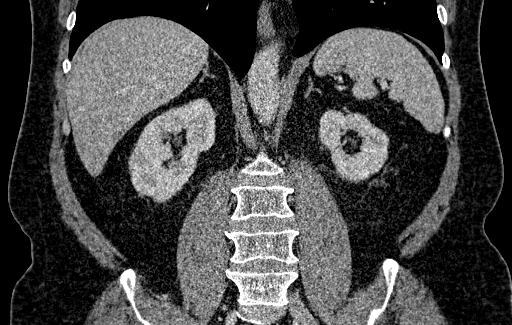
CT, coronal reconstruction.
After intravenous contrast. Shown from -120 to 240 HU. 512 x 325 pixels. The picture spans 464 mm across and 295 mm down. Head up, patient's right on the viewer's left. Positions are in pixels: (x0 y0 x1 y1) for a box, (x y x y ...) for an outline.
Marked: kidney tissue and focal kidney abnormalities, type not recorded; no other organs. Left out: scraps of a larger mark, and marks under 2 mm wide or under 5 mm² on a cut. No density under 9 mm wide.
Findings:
Right kidney tissue: outline (200 99 204 99 210 104 215 114 215 139 211 147 207 151 200 152 197 154 199 158 197 160 196 170 186 182 184 187 175 193 171 199 164 202 159 202 151 197 139 194 131 181 131 169 129 161 140 135 150 121 158 117 165 111 187 104 191 101). Left kidney tissue: outline (330 110 337 110 345 115 360 114 368 119 373 126 384 131 388 136 389 148 387 152 387 158 382 168 378 172 370 175 364 181 352 181 347 177 341 175 337 167 331 160 329 149 322 142 319 132 320 121 322 119 323 114).
No focal abnormality is marked in either kidney on this image.